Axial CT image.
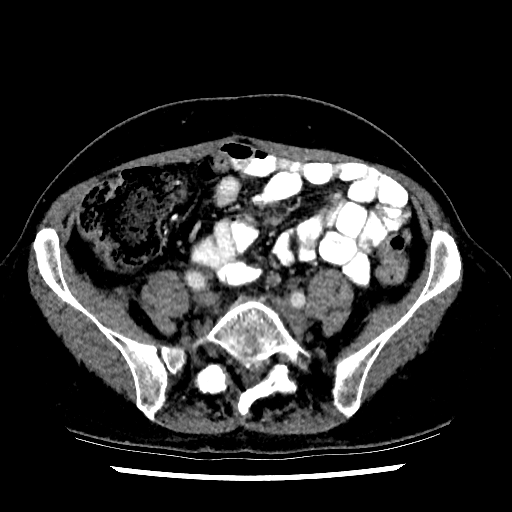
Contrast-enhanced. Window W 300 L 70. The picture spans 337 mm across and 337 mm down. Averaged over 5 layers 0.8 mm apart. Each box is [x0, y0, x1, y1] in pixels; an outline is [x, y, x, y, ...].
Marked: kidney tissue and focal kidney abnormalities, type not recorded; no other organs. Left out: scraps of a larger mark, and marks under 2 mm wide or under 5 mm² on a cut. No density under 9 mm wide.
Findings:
No kidney is on this slice, which lies roughly 6 cm below the level of the kidneys.